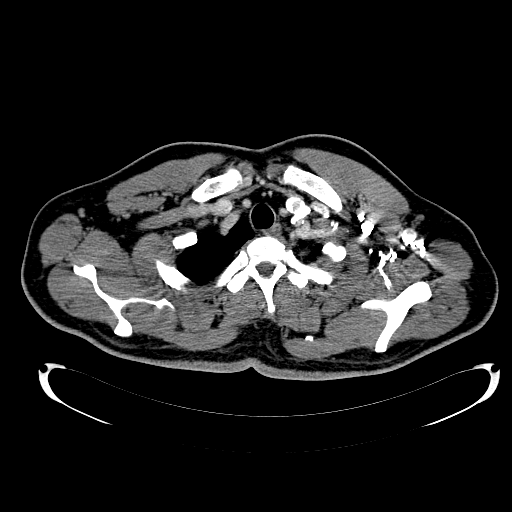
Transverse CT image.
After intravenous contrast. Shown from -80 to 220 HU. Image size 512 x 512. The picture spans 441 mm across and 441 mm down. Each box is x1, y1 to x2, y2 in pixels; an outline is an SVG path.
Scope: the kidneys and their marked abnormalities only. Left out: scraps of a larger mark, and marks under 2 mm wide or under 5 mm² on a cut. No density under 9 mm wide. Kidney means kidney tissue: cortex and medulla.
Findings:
This slice is roughly 23 cm above the level of the kidneys and shows no kidney.